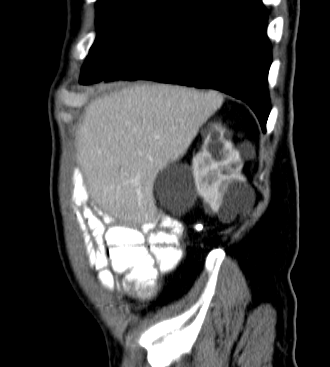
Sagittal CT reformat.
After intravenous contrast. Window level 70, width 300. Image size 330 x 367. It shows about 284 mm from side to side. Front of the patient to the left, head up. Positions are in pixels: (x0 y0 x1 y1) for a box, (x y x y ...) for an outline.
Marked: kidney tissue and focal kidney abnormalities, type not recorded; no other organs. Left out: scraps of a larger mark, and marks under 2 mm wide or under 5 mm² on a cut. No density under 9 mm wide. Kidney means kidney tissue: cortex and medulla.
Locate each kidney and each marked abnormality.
Right kidney tissue: in two parts, outline (208 135 210 136 206 149 216 162 219 162 221 160 224 140 230 139 233 141 241 157 240 161 243 164 241 170 246 178 245 181 236 179 228 186 223 193 223 200 217 212 212 212 208 206 202 205 203 202 198 197 196 182 191 170 194 161 194 156 201 150 203 144 203 136) and (204 120 227 132).
The right kidney has an abnormality of 48 mm, anterior part, outline (173 164 187 165 191 168 196 181 198 195 197 201 193 207 186 214 181 216 181 219 172 219 170 214 158 200 155 194 155 181 157 175 165 166); mean about 15 HU, near water density. 34 mm abnormality of the right kidney, outline (201 127 208 127 215 129 228 127 233 131 232 138 224 141 224 146 222 149 222 155 220 162 214 162 214 160 206 150 210 136 209 135 202 136 201 135); mean about 15 HU, hypodense to the adjacent parenchyma (95 HU). 46 mm abnormality of the right kidney, posterior part, outline (234 179 248 182 254 190 254 205 249 214 240 214 235 218 234 221 230 223 223 223 218 219 217 216 210 216 207 214 205 212 204 205 208 205 214 212 216 212 219 209 219 206 223 199 223 192); mean about 10 HU, close to water in density, lower than the kidney tissue beside it (about 105 HU). 7 mm abnormality of the right kidney, at (230 161 240 170). Abnormality of the right kidney, posterior part, 20 mm, at (236 138 257 164); attenuation near 5 HU, close to water in density.